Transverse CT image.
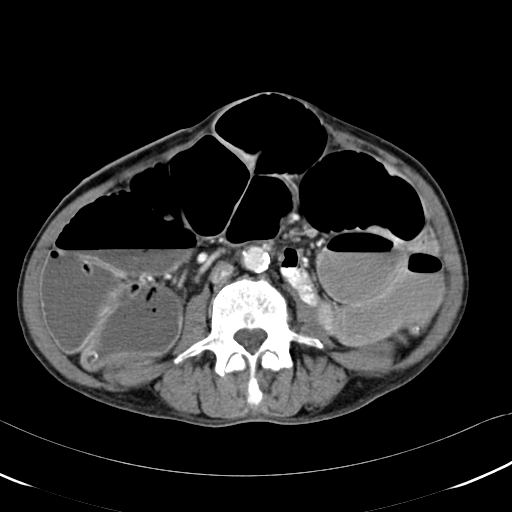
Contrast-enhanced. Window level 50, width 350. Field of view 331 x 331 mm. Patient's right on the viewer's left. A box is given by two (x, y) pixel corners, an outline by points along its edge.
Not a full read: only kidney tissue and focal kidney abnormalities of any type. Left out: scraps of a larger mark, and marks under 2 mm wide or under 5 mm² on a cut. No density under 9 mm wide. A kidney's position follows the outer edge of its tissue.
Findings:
This slice is about 3 cm below the level of the kidneys and shows no kidney.